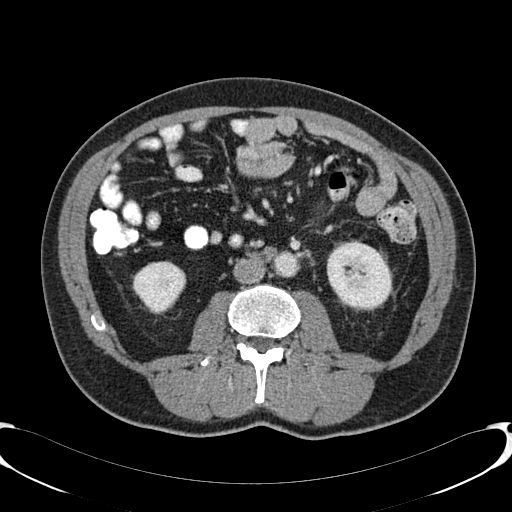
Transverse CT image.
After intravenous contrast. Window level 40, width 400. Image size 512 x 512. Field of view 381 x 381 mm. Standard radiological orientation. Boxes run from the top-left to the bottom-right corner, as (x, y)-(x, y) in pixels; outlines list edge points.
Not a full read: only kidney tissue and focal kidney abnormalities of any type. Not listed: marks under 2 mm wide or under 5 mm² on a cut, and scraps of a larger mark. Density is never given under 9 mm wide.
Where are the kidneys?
The right renal parenchyma is at (131, 260)-(187, 315), cut through its lower pole. Left kidney (325, 241)-(394, 310); the slice crosses its lower pole.
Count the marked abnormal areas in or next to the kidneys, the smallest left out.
None.
No focal abnormality is marked in either kidney on this image.